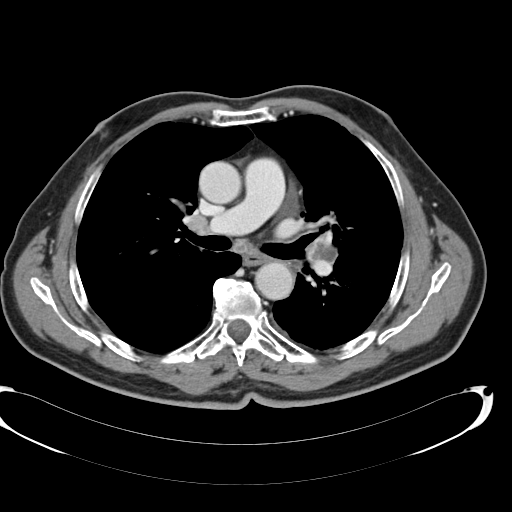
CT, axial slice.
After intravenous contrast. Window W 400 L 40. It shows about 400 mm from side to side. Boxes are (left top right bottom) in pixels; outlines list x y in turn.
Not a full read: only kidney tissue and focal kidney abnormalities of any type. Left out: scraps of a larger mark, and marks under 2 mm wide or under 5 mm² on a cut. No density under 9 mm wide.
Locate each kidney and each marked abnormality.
No kidney is on this slice, which lies about 17 cm above the level of the kidney.